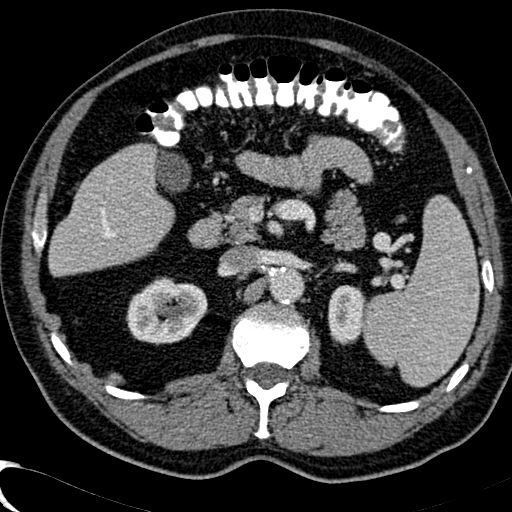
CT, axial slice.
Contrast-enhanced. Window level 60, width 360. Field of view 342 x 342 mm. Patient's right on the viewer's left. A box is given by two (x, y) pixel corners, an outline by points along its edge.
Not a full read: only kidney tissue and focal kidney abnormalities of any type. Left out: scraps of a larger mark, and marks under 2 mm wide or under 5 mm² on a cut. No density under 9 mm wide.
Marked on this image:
Right kidney tissue: outline (162, 278) (169, 278) (176, 284) (192, 284) (193, 286) (196, 286) (199, 289) (201, 289) (204, 292) (205, 297) (207, 298) (207, 313) (201, 318) (198, 325) (187, 337) (182, 338) (181, 340) (175, 343) (147, 343) (146, 341) (142, 341) (136, 338) (130, 331) (129, 320) (127, 319) (127, 316) (129, 315) (130, 302) (145, 287) (149, 286) (154, 281) (161, 280), cut through its upper third. Left kidney tissue: outline (341, 286) (355, 287) (362, 293) (365, 301) (364, 307) (362, 308) (361, 320) (359, 321) (359, 330) (361, 331) (361, 334) (355, 340) (348, 341) (347, 343) (340, 343) (339, 341) (335, 340) (332, 337) (331, 329) (329, 328) (329, 302) (331, 301) (332, 293) (338, 287); the slice crosses its upper third.
No focal abnormality is marked in either kidney on this image.